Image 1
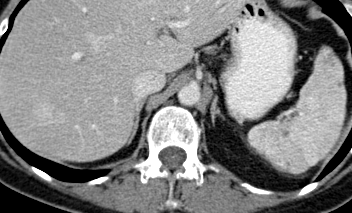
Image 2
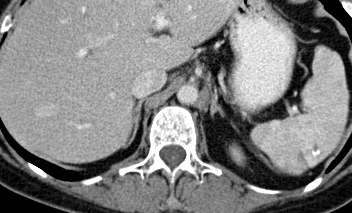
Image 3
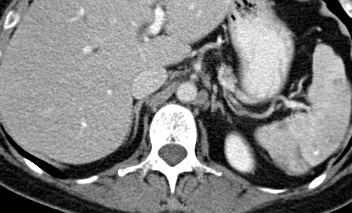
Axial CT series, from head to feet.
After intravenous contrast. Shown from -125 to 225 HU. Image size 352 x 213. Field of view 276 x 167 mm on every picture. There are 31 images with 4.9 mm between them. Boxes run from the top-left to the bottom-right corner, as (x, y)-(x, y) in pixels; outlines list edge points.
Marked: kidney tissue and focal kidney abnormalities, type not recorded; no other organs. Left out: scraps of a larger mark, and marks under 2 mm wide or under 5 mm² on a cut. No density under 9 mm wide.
The left kidney comes into view on image 3. On image 3, left kidney (224, 133)-(255, 173). Images 1 to 3: no focal abnormality recorded.
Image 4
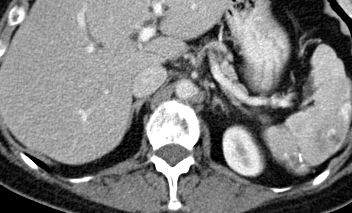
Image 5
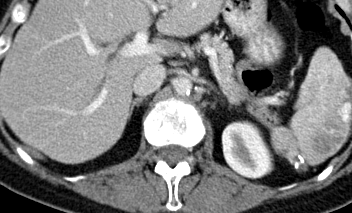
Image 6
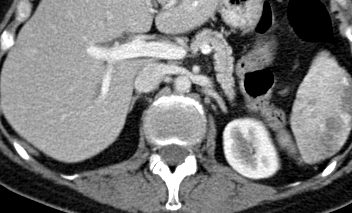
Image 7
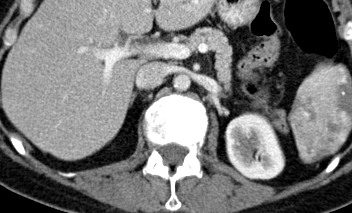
Image 4: left kidney (220, 126)-(265, 178). Images 4 to 7: no focal abnormality recorded.
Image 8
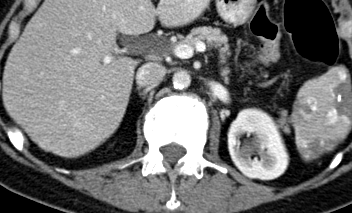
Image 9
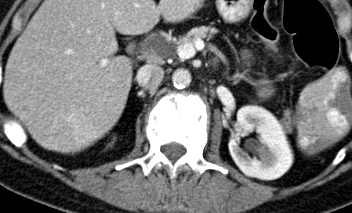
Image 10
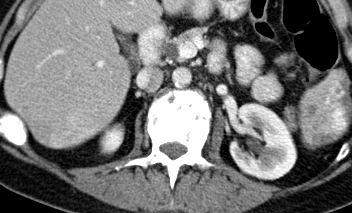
The right kidney comes into view on image 10. On image 10, right kidney (100, 125)-(125, 154) and left kidney (228, 102)-(298, 182). No focal abnormality is marked on images 8 to 10.
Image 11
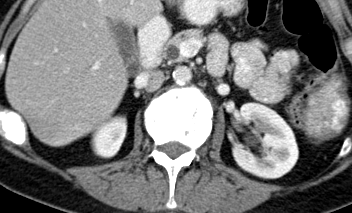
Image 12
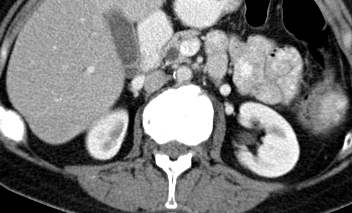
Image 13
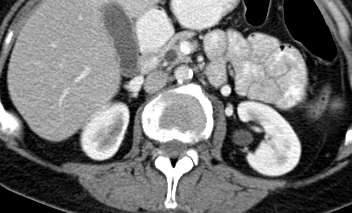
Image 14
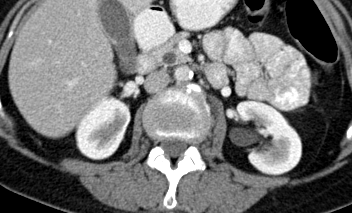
Image 14: right kidney (75, 96)-(133, 161) and left kidney (236, 99)-(304, 177). No focal abnormality is marked on images 11 to 14.
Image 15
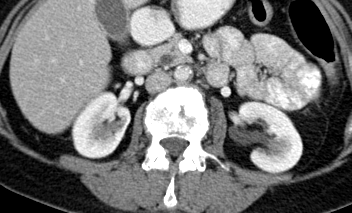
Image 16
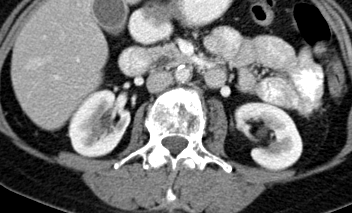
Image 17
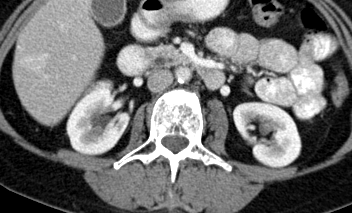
On image 16, right kidney (68, 88)-(132, 159) and left kidney (234, 101)-(304, 171). Images 15 to 17: no focal abnormality recorded.
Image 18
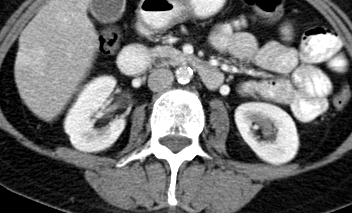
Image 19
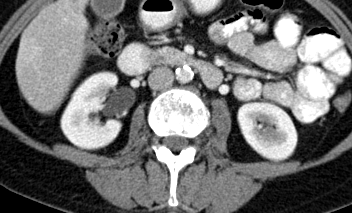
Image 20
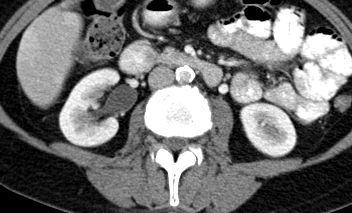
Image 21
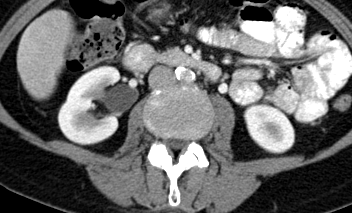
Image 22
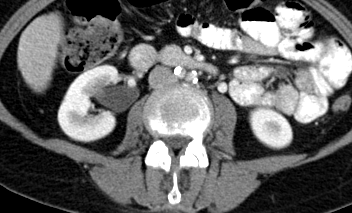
Image 21: right kidney (56, 65)-(121, 146) and left kidney (244, 103)-(296, 154). No focal abnormality is marked on images 18 to 22.
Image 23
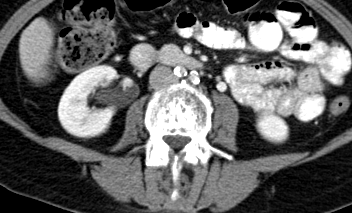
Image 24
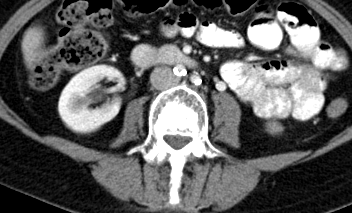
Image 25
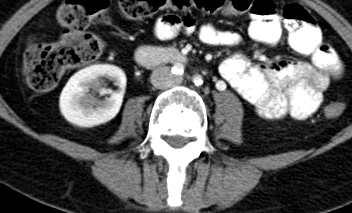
On image 24, right kidney (56, 63)-(125, 133). No focal abnormality is marked on images 23 to 25. The left kidney ends on image 23.
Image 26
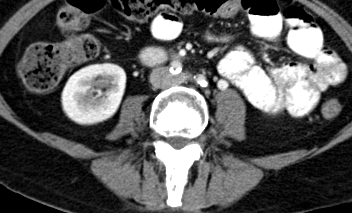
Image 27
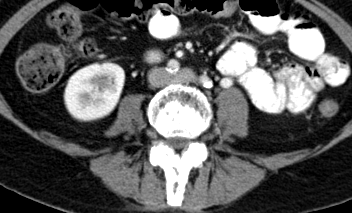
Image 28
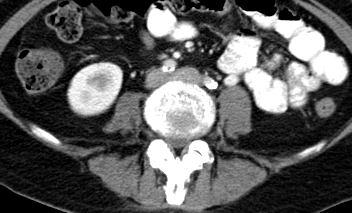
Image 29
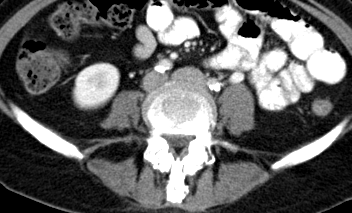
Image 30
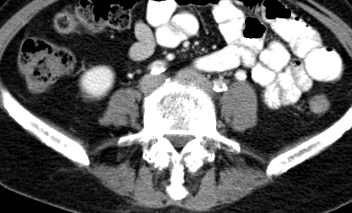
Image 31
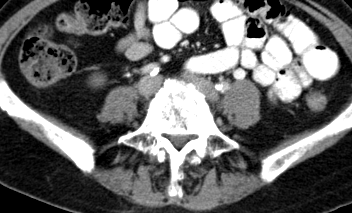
On image 27, right kidney (63, 61)-(126, 121). No focal abnormality is marked on images 26 to 31. Right kidney: last seen on image 30.
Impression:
The right kidney measures about 12 cm from pole to pole (tissue volume about 130 mL), with no marked focal abnormalities.
The left kidney measures about 11.5 cm from pole to pole (tissue volume about 140 mL), with no marked focal abnormalities.